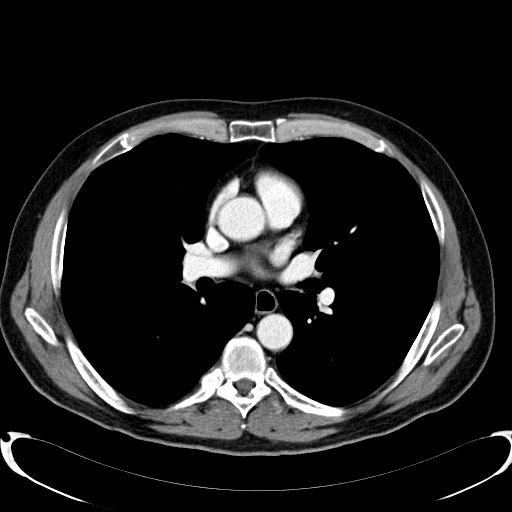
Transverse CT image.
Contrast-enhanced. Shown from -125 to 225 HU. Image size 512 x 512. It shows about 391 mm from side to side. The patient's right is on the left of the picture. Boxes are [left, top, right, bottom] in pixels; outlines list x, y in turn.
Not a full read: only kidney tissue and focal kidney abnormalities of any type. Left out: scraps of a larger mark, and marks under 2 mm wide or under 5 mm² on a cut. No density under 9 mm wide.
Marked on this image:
This slice is roughly 16 cm above the level of the kidney and shows no kidney.